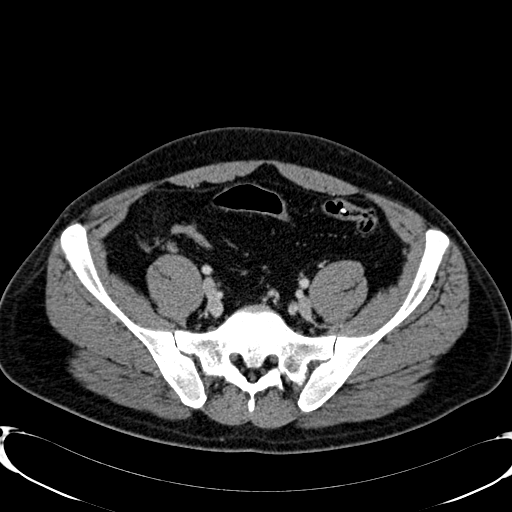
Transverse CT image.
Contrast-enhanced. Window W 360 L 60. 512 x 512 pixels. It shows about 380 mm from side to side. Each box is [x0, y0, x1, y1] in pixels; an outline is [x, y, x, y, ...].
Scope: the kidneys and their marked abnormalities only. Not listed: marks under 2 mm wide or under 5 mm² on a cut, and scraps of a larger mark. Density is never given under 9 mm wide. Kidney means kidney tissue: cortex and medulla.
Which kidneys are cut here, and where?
No kidney is on this slice, which lies roughly 13 cm below the level of the kidneys.
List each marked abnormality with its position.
None.